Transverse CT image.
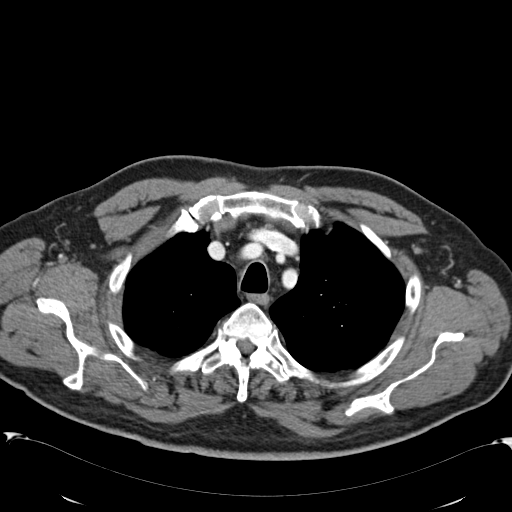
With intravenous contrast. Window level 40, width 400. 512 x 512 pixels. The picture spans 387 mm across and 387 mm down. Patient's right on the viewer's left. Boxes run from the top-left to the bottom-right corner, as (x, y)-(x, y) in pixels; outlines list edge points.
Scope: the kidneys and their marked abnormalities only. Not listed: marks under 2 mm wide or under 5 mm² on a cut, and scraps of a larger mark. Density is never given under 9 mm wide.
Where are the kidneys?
The slice lies above the level of the kidneys, by roughly 21 cm; no kidney tissue is cut.
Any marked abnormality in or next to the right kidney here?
No.
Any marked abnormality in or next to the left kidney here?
No.